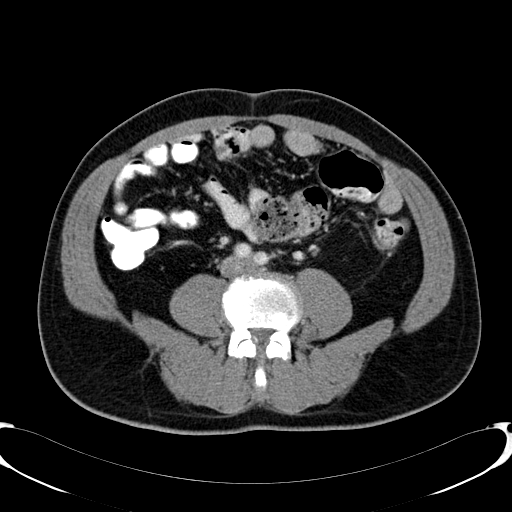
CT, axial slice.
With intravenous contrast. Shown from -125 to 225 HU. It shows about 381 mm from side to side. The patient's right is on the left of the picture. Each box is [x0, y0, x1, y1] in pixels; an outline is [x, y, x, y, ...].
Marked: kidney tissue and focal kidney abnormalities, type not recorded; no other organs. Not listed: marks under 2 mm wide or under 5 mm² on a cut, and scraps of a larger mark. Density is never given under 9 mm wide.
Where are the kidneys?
This slice is about 3 cm below the level of the kidneys and shows no kidney.
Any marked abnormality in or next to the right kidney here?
No.
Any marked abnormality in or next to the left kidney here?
No.